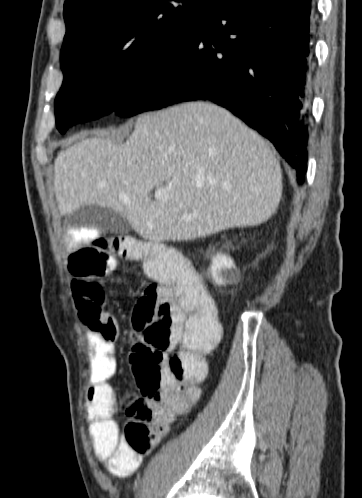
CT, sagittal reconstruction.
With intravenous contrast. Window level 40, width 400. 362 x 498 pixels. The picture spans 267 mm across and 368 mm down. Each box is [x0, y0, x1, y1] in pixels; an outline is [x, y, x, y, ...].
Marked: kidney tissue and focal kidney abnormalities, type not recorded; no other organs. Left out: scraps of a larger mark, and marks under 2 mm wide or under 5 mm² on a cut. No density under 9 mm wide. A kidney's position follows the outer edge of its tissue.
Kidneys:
Right kidney tissue: outline [217, 254, 223, 254, 225, 256, 227, 256, 235, 264, 235, 266, 232, 266, 230, 268, 227, 268, 225, 270, 225, 272, 223, 272, 221, 274, 224, 280, 224, 283, 226, 284, 224, 287, 219, 286, 215, 282, 211, 271, 212, 263].
[{"finding": "focal abnormality", "kidney": "right", "size": "1.5 x 1.4 cm", "density": "about 15 HU inside, close to water in density", "location": "[220, 265, 243, 285]"}]